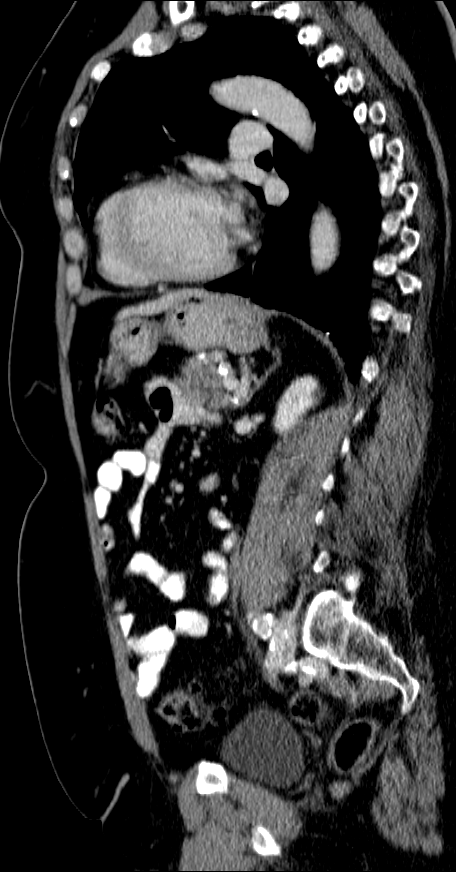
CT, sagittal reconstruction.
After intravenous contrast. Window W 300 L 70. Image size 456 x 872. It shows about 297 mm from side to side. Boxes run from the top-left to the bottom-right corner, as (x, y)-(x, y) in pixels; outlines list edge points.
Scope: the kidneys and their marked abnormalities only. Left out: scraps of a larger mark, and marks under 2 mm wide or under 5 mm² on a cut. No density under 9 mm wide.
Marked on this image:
The left renal parenchyma is at (272, 374)-(320, 436).
- The left kidney has a focal abnormality of 11 x 9 mm, posterior upper pole, at (309, 385)-(327, 403); mean about 10 HU, lower than the kidney tissue beside it (about 145 HU).